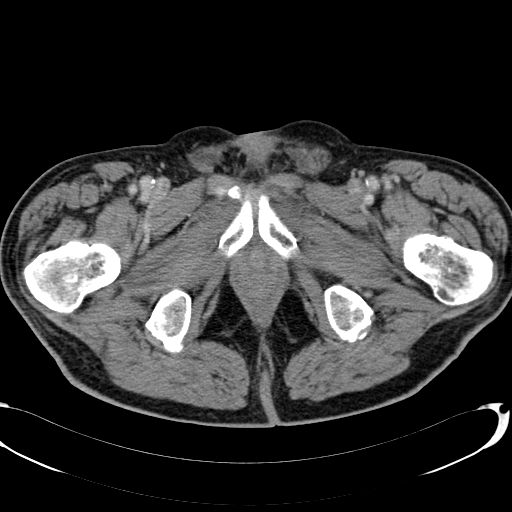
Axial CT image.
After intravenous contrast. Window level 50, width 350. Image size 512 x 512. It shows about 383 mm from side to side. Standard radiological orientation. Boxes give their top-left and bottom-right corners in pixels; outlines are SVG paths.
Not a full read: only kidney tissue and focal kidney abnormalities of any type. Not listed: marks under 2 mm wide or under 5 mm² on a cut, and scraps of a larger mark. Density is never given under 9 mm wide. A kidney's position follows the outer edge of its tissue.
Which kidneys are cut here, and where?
No kidney is on this slice, which lies roughly 14 cm below the level of the kidneys.
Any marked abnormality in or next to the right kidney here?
No.
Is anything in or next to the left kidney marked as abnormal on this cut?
No.